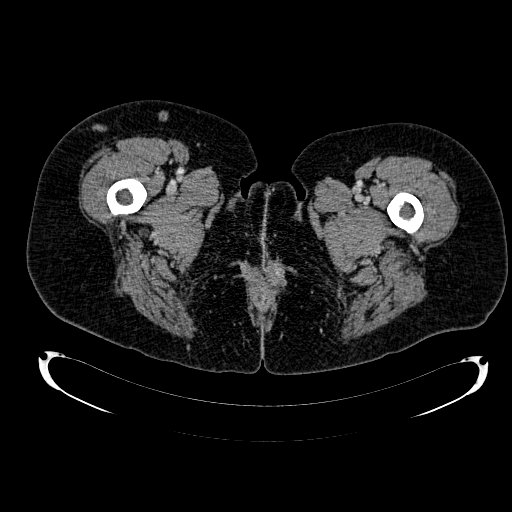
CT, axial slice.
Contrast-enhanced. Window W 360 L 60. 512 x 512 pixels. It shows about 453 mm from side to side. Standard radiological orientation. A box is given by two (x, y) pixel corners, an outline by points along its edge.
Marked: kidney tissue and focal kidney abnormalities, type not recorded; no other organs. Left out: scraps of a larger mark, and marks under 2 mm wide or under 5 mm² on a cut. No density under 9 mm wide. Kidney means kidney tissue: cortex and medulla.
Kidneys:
The slice lies below the level of the kidneys, by about 24 cm; no kidney tissue is cut.